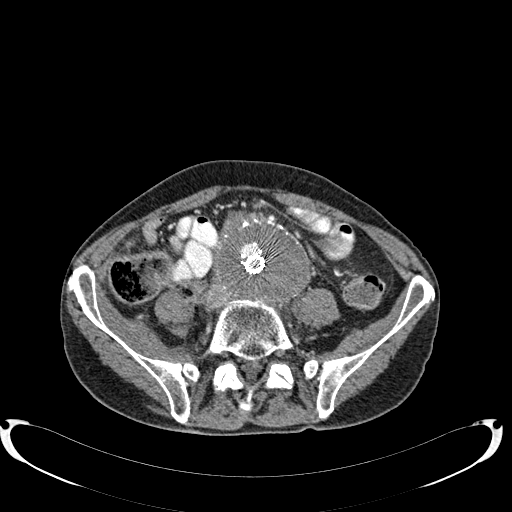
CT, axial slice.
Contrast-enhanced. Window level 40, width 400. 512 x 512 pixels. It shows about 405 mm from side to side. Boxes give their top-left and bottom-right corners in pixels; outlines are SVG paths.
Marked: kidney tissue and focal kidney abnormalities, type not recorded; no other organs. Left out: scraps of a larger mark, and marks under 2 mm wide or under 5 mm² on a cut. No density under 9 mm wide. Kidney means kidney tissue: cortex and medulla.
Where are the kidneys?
No kidney is on this slice, which lies roughly 3 cm below the level of the kidney.
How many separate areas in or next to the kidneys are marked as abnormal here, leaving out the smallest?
None.